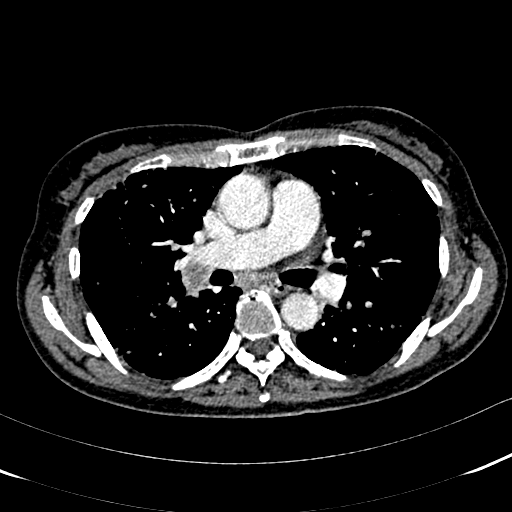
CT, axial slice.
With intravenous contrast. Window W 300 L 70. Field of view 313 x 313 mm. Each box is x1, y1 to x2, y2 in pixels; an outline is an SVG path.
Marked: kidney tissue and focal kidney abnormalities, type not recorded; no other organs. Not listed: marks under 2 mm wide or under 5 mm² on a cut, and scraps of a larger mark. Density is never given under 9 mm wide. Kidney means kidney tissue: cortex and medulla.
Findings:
No kidney is on this slice, which lies roughly 12 cm above the level of the kidneys.